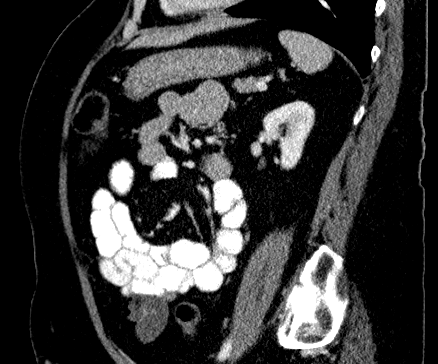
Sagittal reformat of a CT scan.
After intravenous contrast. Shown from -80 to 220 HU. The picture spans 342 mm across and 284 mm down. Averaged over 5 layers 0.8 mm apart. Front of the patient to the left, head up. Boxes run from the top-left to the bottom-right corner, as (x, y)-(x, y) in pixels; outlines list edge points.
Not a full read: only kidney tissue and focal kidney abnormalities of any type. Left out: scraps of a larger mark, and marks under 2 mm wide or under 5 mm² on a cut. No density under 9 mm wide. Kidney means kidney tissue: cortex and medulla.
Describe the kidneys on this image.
Left kidney (262, 99)-(316, 171).
No focal lesion is recorded in the left kidney on this cut.